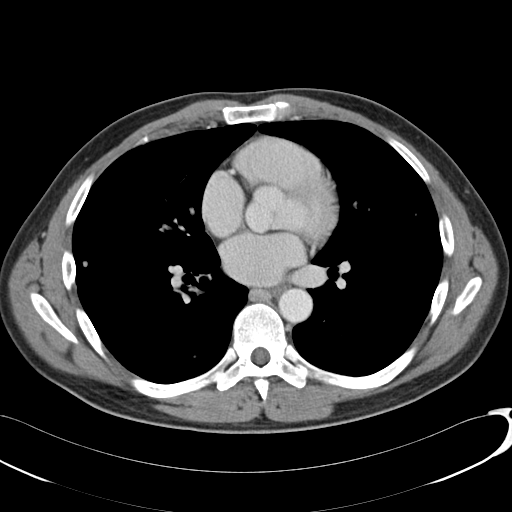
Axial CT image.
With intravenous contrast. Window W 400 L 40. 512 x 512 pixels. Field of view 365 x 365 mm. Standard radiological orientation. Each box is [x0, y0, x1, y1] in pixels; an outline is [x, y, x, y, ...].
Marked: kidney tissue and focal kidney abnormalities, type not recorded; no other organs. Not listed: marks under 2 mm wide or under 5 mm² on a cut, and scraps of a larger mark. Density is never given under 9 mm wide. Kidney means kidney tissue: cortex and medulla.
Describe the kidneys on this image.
No kidney is on this slice, which lies roughly 12 cm above the level of the kidneys.